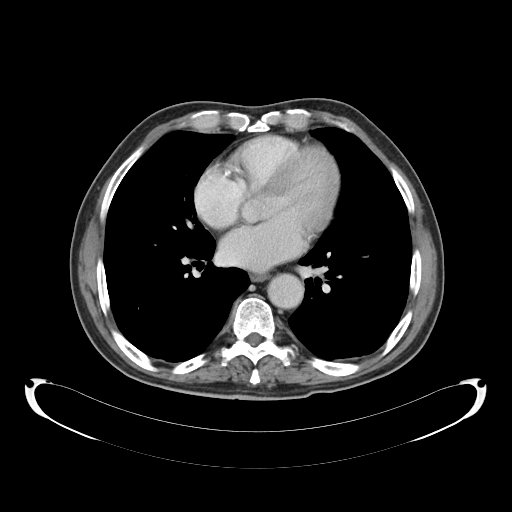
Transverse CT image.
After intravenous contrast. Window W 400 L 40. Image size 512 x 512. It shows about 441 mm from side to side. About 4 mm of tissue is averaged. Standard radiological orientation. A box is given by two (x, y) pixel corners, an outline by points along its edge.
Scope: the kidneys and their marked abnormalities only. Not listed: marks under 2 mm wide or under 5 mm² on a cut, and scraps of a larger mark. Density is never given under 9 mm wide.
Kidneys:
No kidney is on this slice, which lies roughly 10 cm above the level of the kidneys.